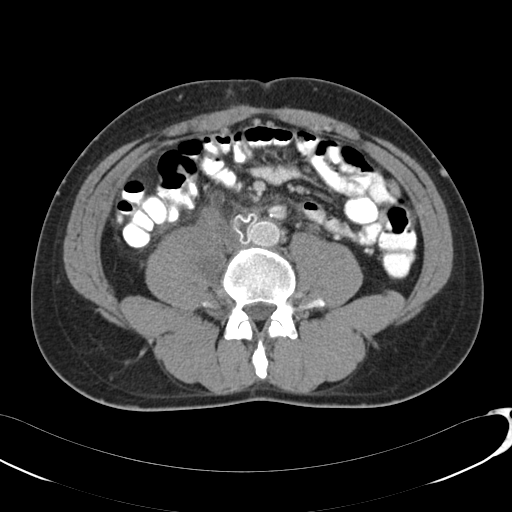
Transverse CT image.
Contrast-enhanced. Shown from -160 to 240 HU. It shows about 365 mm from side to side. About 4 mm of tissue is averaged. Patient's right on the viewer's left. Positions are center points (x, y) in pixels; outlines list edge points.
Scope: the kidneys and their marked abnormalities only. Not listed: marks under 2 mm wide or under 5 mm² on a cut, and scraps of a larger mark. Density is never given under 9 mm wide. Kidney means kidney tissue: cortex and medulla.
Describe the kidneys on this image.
No kidney is on this slice, which lies less than 3 cm below the level of the kidneys.